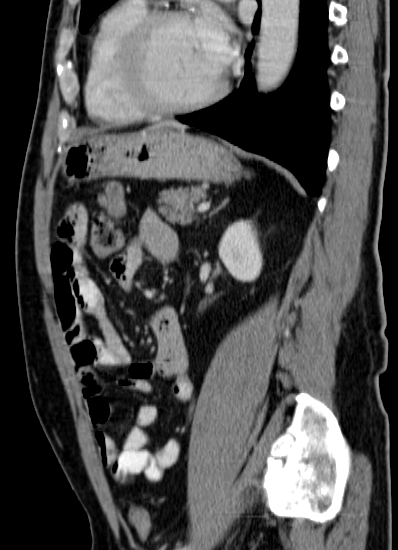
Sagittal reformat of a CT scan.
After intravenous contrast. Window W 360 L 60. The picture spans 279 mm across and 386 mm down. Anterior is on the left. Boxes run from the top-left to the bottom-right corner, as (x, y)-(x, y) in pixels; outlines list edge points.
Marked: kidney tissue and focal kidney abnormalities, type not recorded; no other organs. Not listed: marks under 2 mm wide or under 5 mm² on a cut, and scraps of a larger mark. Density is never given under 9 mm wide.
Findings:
Left kidney tissue: outline (237, 221) (248, 221) (253, 226) (261, 251) (260, 273) (257, 278) (250, 282) (241, 282) (234, 278) (229, 273) (229, 271) (219, 256) (219, 246) (223, 234) (231, 225).
No focal abnormality is marked in the left kidney on this image.